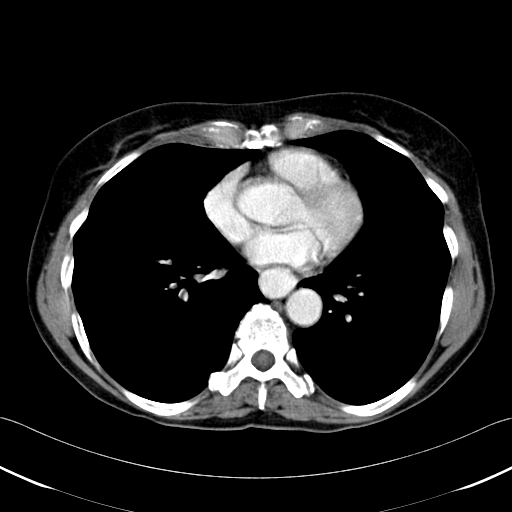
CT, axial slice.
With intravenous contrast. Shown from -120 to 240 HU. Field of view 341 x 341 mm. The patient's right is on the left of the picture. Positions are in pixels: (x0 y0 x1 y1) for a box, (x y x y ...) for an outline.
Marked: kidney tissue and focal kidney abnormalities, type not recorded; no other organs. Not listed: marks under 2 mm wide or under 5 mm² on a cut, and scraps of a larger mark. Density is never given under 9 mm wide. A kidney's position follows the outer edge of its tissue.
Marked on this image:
No kidney is on this slice, which lies about 7 cm above the level of the kidneys.